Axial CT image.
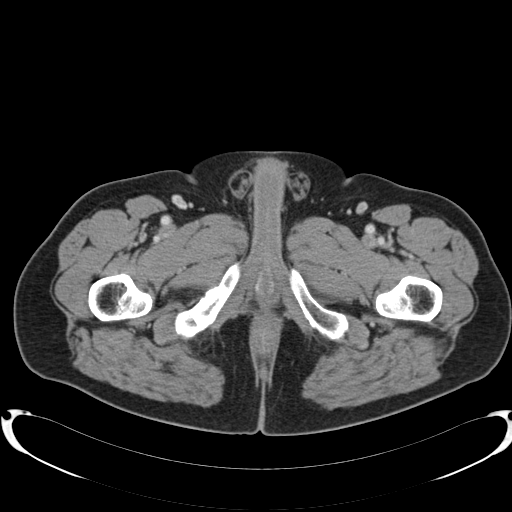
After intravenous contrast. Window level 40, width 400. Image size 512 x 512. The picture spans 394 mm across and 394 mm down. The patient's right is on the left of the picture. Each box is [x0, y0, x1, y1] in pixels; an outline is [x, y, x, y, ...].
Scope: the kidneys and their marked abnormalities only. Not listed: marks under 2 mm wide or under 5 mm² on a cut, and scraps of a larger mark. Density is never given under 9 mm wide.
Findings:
No kidney is on this slice, which lies roughly 24 cm below the level of the kidneys.